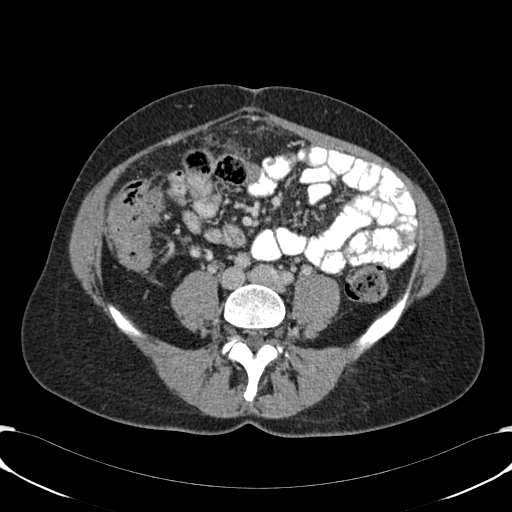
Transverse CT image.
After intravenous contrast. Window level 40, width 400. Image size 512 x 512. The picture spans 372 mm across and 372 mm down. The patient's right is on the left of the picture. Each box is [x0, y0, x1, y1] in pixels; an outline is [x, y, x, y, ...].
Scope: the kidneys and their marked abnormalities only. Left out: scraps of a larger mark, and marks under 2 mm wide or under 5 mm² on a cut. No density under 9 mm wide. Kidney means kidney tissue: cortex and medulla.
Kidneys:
The slice lies below the level of the kidneys, by less than 3 cm; no kidney tissue is cut.